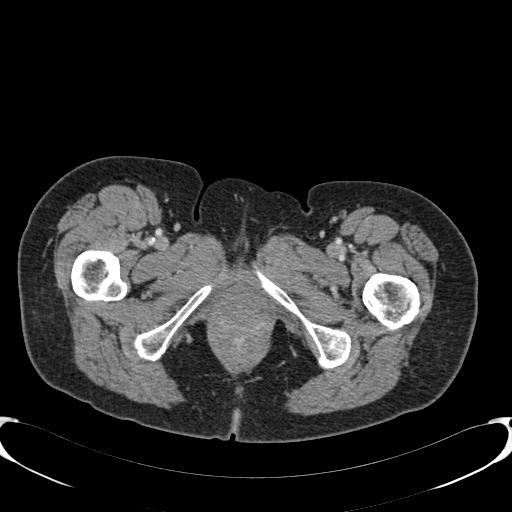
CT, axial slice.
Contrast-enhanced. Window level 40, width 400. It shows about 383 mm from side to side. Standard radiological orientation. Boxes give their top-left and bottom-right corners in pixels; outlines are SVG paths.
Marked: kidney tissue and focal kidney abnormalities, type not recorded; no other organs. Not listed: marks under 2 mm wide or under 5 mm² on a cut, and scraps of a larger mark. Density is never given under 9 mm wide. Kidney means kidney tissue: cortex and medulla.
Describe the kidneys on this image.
This slice is about 21 cm below the level of the kidneys and shows no kidney.